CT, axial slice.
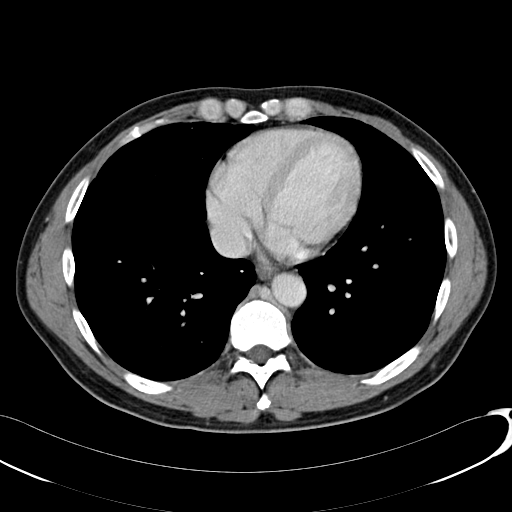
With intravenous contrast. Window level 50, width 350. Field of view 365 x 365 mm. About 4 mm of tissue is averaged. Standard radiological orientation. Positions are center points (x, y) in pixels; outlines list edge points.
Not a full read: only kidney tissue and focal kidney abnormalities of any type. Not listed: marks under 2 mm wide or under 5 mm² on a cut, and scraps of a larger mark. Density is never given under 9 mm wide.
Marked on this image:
The slice lies above the level of the kidneys, by roughly 9 cm; no kidney tissue is cut.